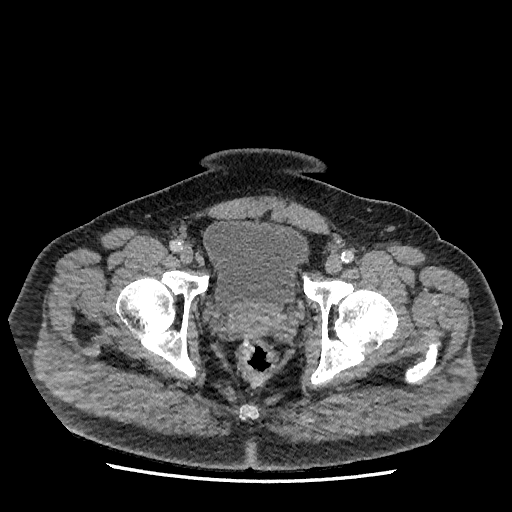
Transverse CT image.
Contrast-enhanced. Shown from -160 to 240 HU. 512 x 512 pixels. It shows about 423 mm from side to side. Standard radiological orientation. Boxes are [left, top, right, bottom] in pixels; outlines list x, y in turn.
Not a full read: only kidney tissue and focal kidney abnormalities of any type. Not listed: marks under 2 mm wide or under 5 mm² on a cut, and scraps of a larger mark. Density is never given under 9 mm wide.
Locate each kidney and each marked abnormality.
The slice lies below the level of the kidneys, by roughly 14 cm; no kidney tissue is cut.